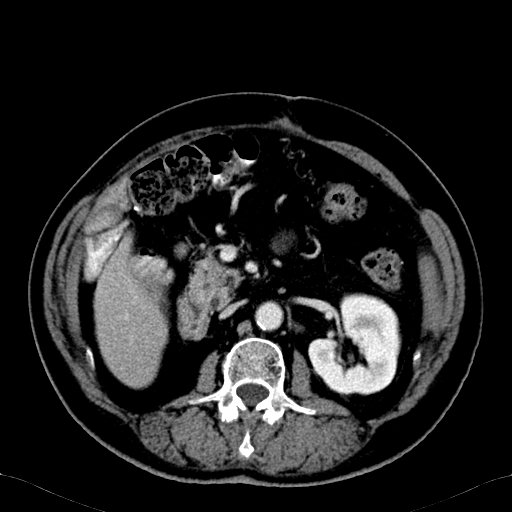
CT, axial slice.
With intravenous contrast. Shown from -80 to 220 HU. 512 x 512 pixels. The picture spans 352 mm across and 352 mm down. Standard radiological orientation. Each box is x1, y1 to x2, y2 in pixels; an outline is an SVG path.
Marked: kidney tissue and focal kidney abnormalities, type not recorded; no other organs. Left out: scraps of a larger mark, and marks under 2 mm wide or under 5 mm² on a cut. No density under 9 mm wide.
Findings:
The right kidney is absent. Left kidney x1=306 y1=293 x2=401 y2=397.